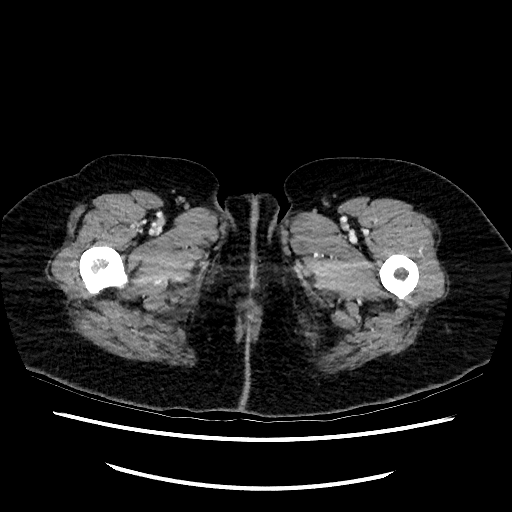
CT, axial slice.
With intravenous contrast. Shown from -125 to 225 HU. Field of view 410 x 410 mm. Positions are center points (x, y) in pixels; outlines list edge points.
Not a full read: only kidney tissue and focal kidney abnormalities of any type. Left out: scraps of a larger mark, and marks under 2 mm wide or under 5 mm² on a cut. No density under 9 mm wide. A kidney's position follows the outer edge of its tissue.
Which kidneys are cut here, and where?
The slice lies below the level of the kidneys, by about 20 cm; no kidney tissue is cut.
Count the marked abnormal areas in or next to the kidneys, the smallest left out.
None.